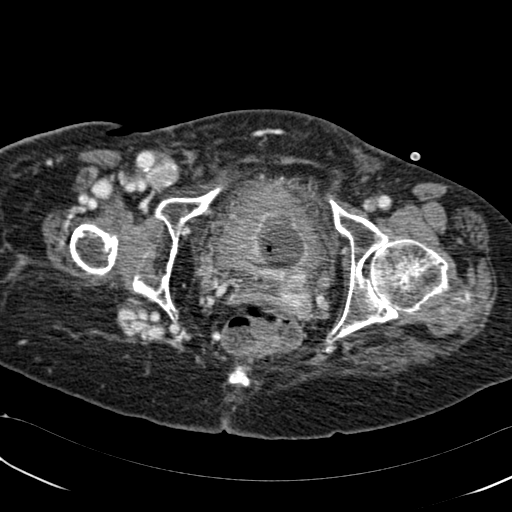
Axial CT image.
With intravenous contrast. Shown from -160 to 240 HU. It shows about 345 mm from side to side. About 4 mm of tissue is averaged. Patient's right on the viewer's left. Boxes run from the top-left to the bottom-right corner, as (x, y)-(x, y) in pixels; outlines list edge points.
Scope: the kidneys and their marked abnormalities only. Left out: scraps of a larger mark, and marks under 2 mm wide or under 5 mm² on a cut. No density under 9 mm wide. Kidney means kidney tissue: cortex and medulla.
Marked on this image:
No kidney is on this slice, which lies roughly 18 cm below the level of the kidney.